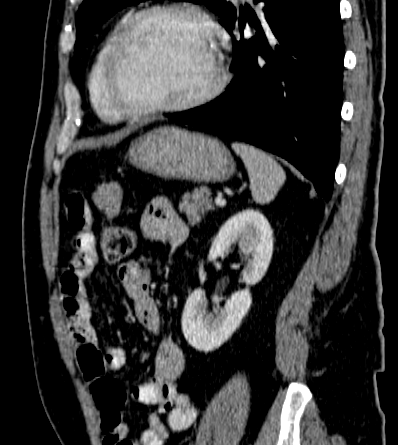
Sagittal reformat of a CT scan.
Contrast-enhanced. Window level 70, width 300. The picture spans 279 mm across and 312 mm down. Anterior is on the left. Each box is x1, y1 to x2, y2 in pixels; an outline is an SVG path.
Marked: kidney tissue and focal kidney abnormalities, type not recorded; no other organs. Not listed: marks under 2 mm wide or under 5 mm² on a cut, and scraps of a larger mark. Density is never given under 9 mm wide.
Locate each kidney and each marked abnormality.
Left kidney tissue: x1=180 y1=208 x2=275 y2=353.
The left kidney shows no marked focal lesion here.